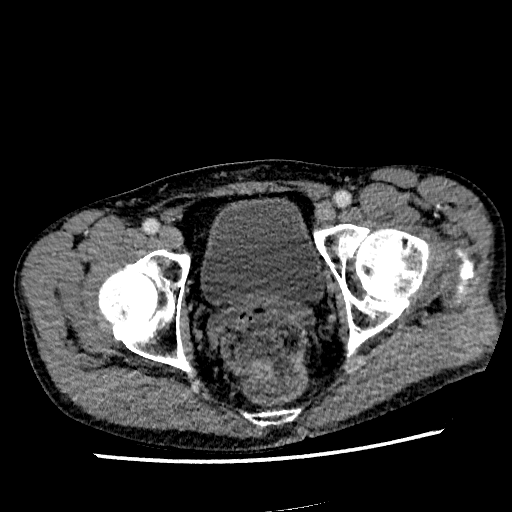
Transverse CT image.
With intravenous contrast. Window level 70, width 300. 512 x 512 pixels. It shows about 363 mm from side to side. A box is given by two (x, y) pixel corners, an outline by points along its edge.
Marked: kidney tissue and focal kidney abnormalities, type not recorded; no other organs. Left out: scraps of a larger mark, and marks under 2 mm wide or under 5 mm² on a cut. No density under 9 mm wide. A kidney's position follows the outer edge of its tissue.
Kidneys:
This slice is roughly 14 cm below the level of the kidneys and shows no kidney.